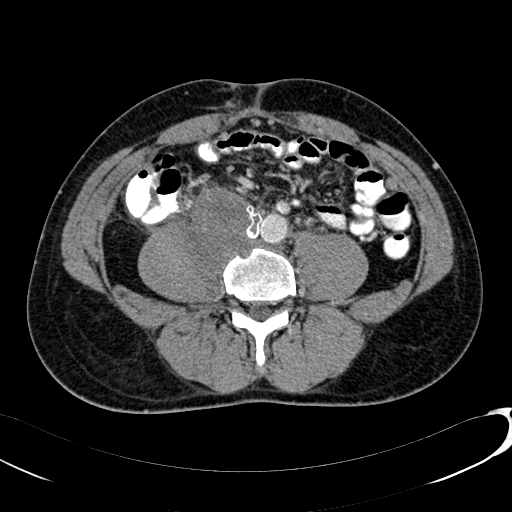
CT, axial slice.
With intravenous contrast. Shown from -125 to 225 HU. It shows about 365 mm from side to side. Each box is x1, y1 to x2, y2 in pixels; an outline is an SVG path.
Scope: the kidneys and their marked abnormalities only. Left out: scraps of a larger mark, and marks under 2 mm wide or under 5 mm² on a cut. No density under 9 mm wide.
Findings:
This slice is about 3 cm below the level of the kidneys and shows no kidney.